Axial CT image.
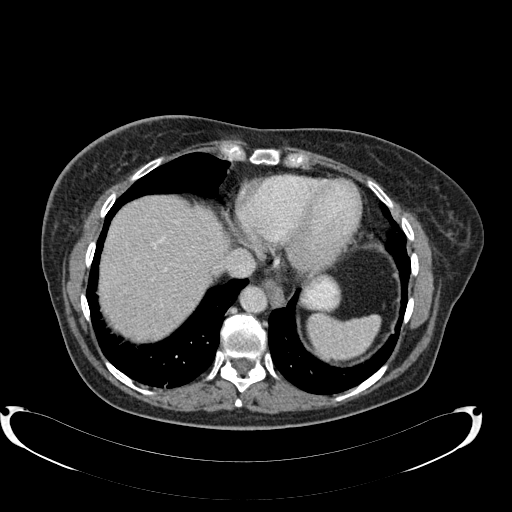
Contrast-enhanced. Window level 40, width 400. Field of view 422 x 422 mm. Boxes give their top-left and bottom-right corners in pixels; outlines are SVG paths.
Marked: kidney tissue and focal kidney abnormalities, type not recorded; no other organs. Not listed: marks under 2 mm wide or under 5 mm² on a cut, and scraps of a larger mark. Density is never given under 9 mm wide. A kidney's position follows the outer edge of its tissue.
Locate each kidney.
This slice is roughly 5 cm above the level of the kidneys and shows no kidney.
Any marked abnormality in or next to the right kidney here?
No.
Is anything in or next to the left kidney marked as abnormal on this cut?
No.